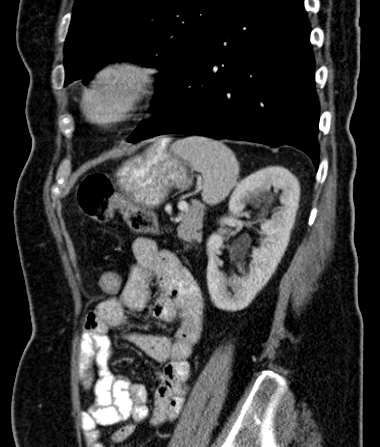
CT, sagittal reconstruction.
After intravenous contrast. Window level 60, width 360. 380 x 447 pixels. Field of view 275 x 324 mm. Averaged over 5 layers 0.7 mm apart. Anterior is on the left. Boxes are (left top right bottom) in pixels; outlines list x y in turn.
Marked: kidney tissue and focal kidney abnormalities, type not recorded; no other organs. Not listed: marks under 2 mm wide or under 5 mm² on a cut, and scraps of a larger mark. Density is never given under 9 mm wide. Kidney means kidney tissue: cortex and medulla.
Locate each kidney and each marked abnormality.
Left kidney tissue: (204 164 302 314).
The left kidney shows no marked focal lesion here.